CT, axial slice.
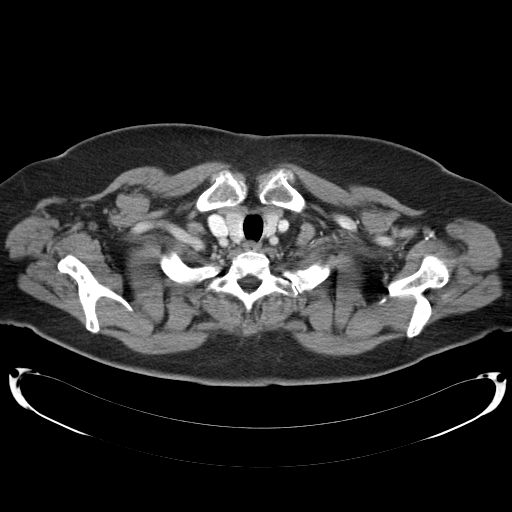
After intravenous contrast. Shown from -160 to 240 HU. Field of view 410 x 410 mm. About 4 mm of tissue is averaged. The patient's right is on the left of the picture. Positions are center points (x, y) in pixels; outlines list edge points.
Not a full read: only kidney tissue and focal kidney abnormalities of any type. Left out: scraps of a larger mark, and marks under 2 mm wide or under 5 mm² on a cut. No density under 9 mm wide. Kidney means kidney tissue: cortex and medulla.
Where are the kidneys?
This slice is about 31 cm above the level of the kidney and shows no kidney.
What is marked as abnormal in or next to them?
None.